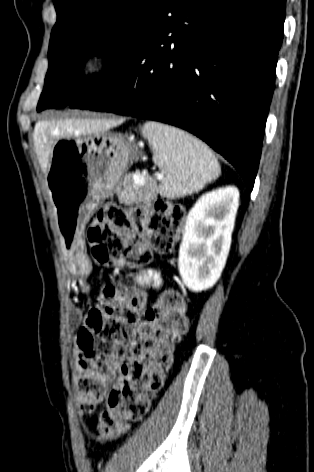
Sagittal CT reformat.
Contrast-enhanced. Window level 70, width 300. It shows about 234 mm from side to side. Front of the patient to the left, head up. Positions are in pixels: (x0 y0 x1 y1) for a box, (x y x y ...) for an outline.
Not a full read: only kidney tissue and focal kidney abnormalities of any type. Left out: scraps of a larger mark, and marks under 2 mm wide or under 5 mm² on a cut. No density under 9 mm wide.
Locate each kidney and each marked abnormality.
The left renal parenchyma is at (176 183 242 294).
The left kidney shows no marked abnormality here.